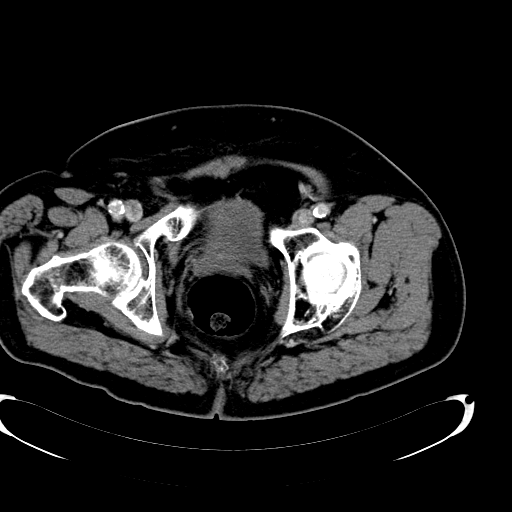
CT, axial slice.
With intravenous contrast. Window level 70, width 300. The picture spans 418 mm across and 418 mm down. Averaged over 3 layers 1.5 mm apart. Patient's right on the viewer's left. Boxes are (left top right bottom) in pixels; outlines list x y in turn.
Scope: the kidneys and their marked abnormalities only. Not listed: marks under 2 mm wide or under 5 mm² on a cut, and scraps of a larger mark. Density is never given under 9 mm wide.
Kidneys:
The slice lies below the level of the kidneys, by about 15 cm; no kidney tissue is cut.